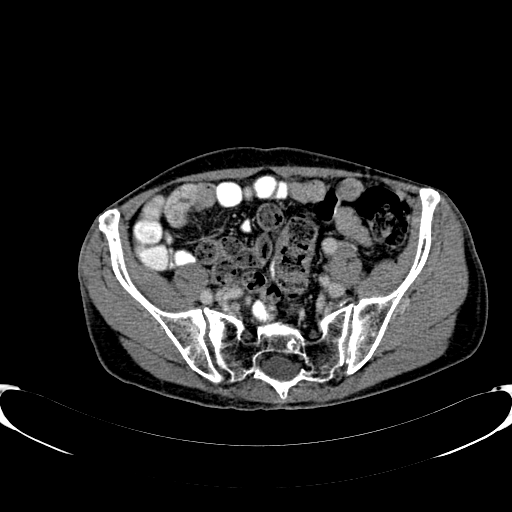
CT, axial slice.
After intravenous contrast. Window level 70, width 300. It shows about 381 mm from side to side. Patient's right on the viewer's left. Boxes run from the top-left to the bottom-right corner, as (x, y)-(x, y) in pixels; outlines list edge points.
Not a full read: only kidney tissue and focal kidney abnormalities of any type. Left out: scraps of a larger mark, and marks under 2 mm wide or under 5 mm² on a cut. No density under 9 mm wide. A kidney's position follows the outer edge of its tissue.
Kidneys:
This slice is roughly 6 cm below the level of the kidneys and shows no kidney.